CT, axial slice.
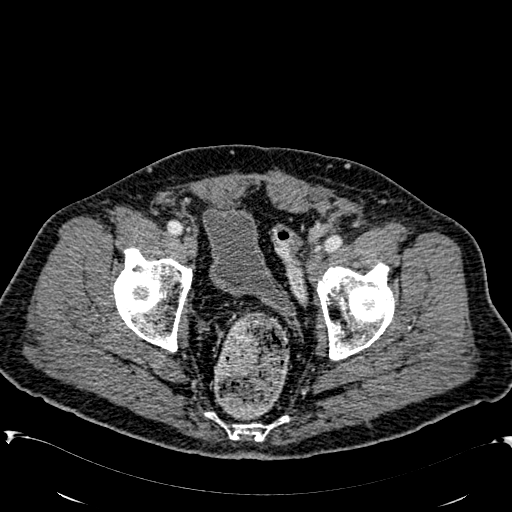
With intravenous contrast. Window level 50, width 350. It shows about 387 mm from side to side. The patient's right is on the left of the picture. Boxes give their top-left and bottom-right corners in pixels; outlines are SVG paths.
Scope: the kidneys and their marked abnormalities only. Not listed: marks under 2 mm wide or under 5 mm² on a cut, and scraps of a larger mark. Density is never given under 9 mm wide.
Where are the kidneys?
No kidney is on this slice, which lies roughly 16 cm below the level of the kidneys.
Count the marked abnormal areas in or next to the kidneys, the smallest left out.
None.